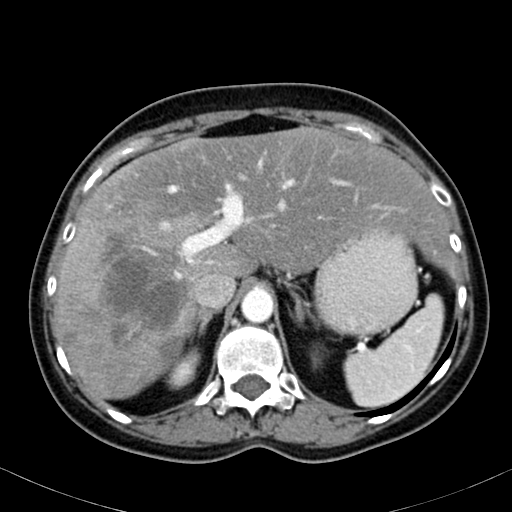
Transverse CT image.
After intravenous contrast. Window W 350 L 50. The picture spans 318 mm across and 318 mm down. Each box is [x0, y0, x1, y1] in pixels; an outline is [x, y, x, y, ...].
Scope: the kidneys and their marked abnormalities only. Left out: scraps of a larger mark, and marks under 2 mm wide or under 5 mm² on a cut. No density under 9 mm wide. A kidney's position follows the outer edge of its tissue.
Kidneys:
Right kidney tissue: outline [188, 357, 193, 357, 196, 361, 193, 369, 193, 374, 182, 386, 176, 386, 172, 383, 171, 380, 172, 375, 179, 365], cut through its upper third. This cut lies at the very end of the left kidney.
No focal abnormality is marked in the right kidney on this image.